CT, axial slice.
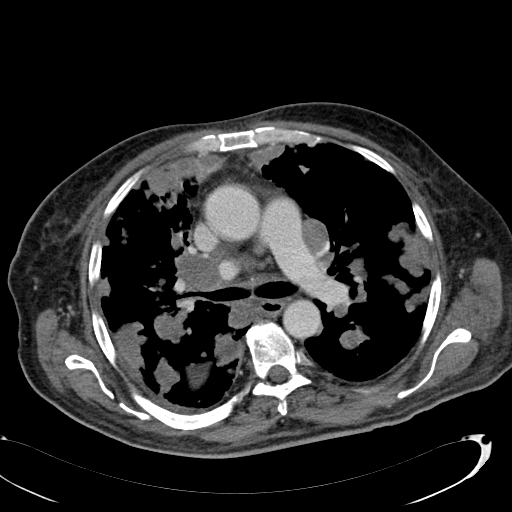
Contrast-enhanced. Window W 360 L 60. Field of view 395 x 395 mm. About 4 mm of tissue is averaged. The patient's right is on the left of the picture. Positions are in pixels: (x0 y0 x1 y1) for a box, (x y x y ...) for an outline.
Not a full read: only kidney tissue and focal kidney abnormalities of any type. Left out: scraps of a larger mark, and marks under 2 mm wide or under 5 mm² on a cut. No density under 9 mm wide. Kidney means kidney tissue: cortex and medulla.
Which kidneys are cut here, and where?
No kidney is on this slice, which lies roughly 15 cm above the level of the kidneys.
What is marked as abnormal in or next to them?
None.